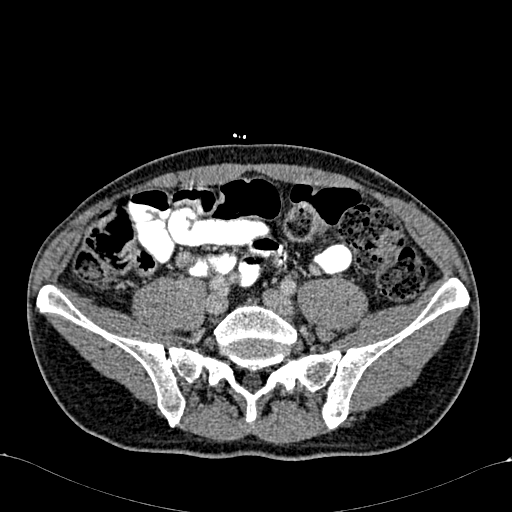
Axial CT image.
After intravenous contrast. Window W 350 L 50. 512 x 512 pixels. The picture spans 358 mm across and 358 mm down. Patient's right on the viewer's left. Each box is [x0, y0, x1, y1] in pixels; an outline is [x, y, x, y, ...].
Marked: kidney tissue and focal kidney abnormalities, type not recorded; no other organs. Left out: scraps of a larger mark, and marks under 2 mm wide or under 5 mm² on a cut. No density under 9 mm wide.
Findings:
The slice lies below the level of the kidney, by about 5 cm; no kidney tissue is cut.